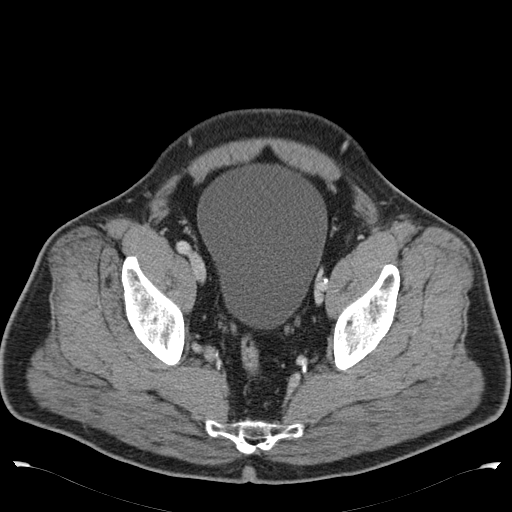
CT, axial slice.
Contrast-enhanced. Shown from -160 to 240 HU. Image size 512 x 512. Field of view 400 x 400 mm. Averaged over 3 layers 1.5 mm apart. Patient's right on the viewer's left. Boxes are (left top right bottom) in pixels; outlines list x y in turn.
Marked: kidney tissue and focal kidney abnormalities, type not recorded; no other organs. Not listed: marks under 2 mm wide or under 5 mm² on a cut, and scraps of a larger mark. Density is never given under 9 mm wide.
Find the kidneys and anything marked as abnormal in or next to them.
No kidney is on this slice, which lies roughly 14 cm below the level of the kidneys.